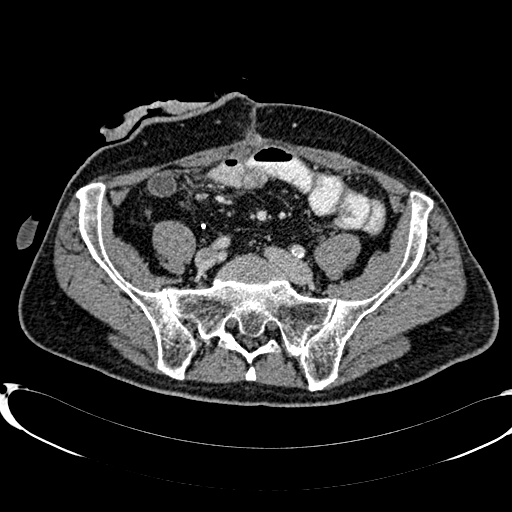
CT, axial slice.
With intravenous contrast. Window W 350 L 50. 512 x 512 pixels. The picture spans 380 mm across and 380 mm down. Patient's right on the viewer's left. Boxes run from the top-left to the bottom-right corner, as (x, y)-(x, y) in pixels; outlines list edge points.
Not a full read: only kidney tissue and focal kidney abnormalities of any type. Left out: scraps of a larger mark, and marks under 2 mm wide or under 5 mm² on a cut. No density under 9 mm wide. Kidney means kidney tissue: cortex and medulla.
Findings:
No kidney is on this slice, which lies about 5 cm below the level of the kidney.